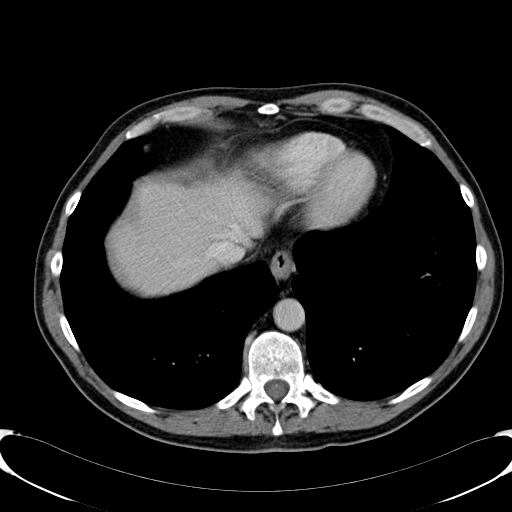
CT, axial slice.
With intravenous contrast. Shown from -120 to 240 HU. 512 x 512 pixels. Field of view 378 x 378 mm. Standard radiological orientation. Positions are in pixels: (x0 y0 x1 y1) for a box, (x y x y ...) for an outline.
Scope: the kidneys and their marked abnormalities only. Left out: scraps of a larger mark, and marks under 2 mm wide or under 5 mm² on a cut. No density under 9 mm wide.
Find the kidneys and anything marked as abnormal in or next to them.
This slice is roughly 6 cm above the level of the kidney and shows no kidney.